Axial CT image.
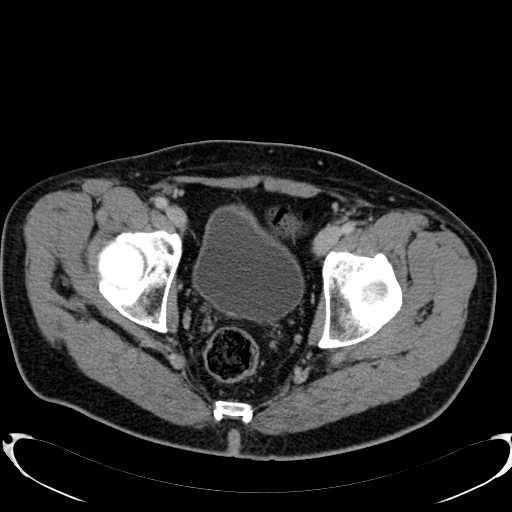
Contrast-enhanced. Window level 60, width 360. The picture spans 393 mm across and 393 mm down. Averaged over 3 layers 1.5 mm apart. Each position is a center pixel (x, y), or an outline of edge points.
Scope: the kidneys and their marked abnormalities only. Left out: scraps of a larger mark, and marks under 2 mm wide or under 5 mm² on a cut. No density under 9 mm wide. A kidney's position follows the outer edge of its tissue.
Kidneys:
This slice is about 15 cm below the level of the kidneys and shows no kidney.